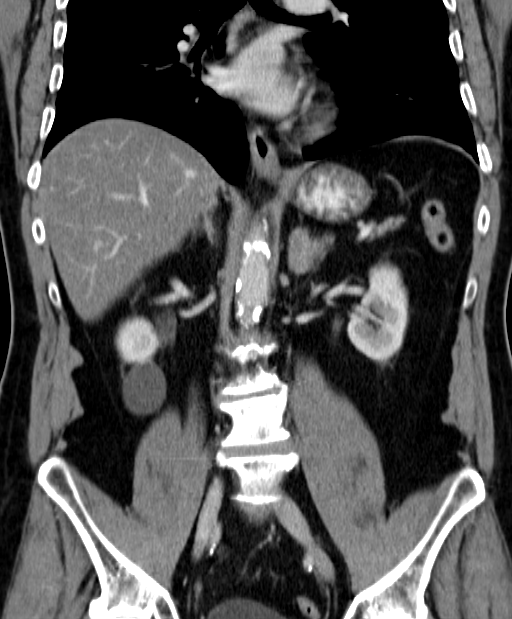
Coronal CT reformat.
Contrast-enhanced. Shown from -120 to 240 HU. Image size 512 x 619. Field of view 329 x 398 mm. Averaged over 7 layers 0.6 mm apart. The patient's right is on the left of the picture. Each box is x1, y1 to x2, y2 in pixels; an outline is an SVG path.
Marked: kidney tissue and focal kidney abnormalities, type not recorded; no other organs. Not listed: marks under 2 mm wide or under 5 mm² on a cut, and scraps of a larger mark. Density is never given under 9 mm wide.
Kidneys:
Right kidney tissue: outline M140 318L150 324L155 335L157 346L151 361L145 363L126 359L121 354L118 341V335L122 327L129 322Z. Left kidney tissue: outline M375 268H391L398 271V278L407 301V325L403 331L401 346L390 360L385 362H376L361 352L354 346L347 333V327L350 319L359 316L375 328H376L379 325L380 321L378 314L364 308L362 305L363 297L370 291L371 274Z.
Lesion of the right kidney, lower third, 34 x 29 mm, at x1=121 y1=361 x2=166 y2=416; about 10 HU inside, near water density, lower than the kidney tissue beside it (about 150 HU).